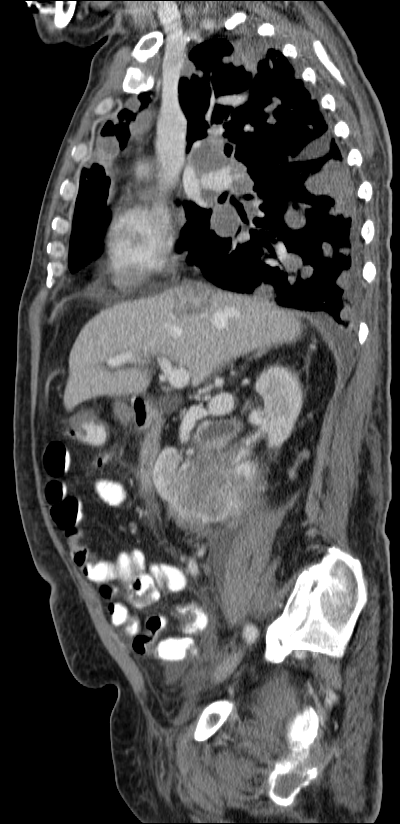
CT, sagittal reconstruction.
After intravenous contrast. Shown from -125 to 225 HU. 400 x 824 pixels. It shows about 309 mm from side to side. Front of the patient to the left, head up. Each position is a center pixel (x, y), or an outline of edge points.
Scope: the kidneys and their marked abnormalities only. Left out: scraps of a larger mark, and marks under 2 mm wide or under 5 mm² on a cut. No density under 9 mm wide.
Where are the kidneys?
Right kidney tissue: in three parts, outline (166, 447) (177, 447) (182, 450) (187, 451) (190, 455) (184, 456) (182, 458) (182, 460) (183, 461) (192, 461) (192, 463) (191, 466) (187, 467) (185, 469) (164, 471) (163, 472) (164, 474) (162, 476) (158, 477) (155, 479) (156, 480) (156, 484) (154, 484) (152, 482) (154, 465) (158, 456), outline (242, 456) (253, 457) (259, 464) (260, 470) (254, 473) (241, 473) (238, 472) (241, 464) (240, 461) (221, 461) (219, 459) (219, 457) (241, 457) and outline (275, 364) (287, 368) (295, 374) (300, 385) (302, 394) (302, 406) (294, 428) (287, 440) (280, 447) (272, 447) (270, 443) (267, 432) (267, 420) (269, 415) (261, 396) (256, 390) (257, 380) (262, 372).
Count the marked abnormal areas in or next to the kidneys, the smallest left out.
One.
85 x 66 mm lesion of the right kidney, outline (201, 455) (216, 457) (222, 461) (241, 461) (241, 466) (238, 470) (239, 472) (253, 473) (256, 471) (262, 471) (265, 473) (263, 478) (265, 484) (259, 494) (260, 509) (258, 513) (242, 518) (245, 523) (237, 529) (244, 531) (238, 536) (229, 539) (217, 539) (214, 537) (196, 536) (189, 531) (180, 529) (166, 516) (169, 511) (168, 501) (159, 495) (159, 491) (156, 486) (155, 479) (162, 475) (164, 473) (163, 471) (183, 469) (189, 467) (194, 461) (197, 461) (199, 459) (198, 457); attenuation near 60 HU, hypodense to the adjacent parenchyma (90 HU).